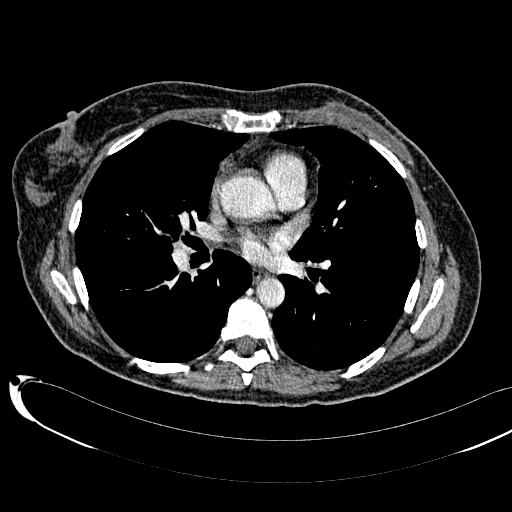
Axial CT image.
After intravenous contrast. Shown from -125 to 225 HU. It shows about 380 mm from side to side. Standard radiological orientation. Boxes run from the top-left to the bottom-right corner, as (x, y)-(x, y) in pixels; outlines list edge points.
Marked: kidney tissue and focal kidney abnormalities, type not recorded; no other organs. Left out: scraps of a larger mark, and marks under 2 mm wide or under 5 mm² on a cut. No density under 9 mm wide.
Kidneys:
This slice is roughly 12 cm above the level of the kidneys and shows no kidney.